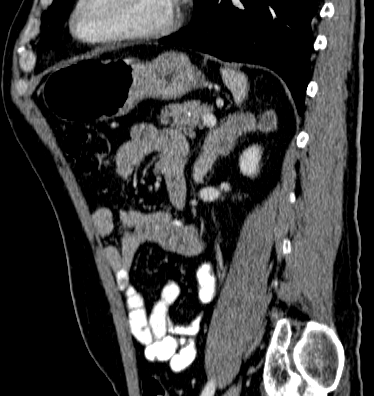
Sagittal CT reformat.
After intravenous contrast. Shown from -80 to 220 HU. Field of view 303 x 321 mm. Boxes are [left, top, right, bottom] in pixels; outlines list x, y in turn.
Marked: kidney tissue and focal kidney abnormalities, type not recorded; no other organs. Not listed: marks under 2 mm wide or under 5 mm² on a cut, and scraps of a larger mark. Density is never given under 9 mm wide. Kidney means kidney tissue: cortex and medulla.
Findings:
Left kidney [237, 144, 264, 180].
The left kidney shows no marked focal lesion here.